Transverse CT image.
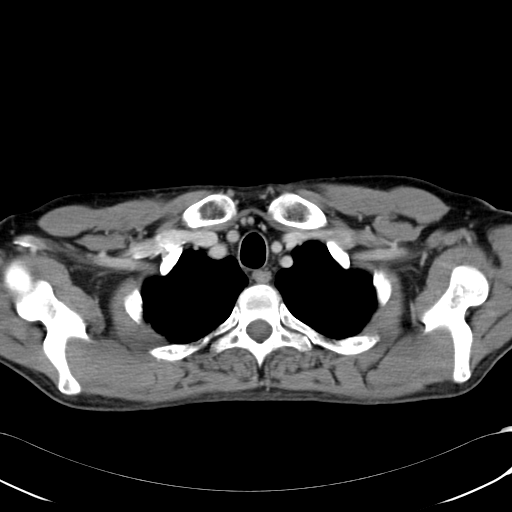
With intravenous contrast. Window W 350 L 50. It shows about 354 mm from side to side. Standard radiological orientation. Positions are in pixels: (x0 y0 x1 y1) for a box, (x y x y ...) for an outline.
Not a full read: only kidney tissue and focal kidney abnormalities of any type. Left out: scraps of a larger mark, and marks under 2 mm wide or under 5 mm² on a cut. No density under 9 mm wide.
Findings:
The slice lies above the level of the kidneys, by roughly 28 cm; no kidney tissue is cut.